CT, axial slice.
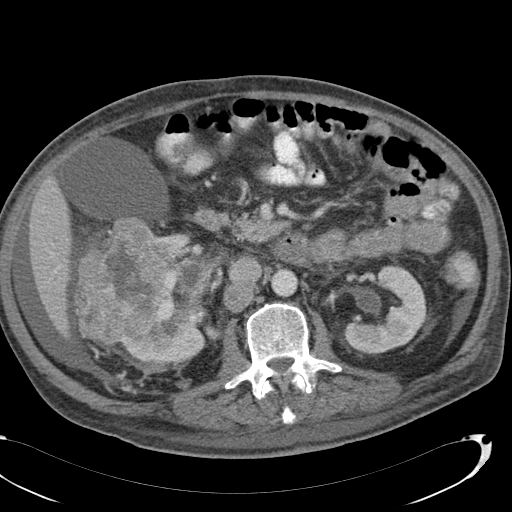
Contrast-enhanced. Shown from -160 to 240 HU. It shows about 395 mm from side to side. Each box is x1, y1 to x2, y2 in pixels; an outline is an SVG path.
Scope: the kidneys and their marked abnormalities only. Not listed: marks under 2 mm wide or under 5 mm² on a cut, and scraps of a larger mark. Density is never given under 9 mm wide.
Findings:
Right kidney tissue: in two parts, outline M176 309L177 319L193 323L194 326L201 333L205 345L199 353L183 363H167V364H171L169 365L173 367H170V368L175 369H164V365L162 363H142L139 359H136L127 351L125 343L131 339L141 336L161 327L164 329L166 323L168 322Z and outline M178 234L187 236L190 239V246L179 259V273L176 274L172 267V256L171 255L172 252L170 248L168 247L167 244L157 241L155 236H173Z. Left kidney x1=343 y1=264 x2=428 y2=356; the slice crosses its middle third.
101 x 81 mm focal lesion of the right kidney, outline M127 217H136L145 223L150 228L158 241L166 243L170 247L172 251V266L176 272V284L172 292L175 302V310L169 321L164 326L142 336L134 338L126 343L105 345L85 338L80 332L76 320L74 306L78 270L80 267L81 258L91 248L99 244L106 238L118 219Z; average density 60 HU, similar to the adjacent parenchyma (65 HU). The right kidney has a focal lesion of 18 x 8 mm, at x1=139 y1=361 x2=165 y2=373.
No focal abnormality is marked in the left kidney on this image.
Impression: two separate marked areas on this image; the largest, on the right, measures 101 x 81 mm.